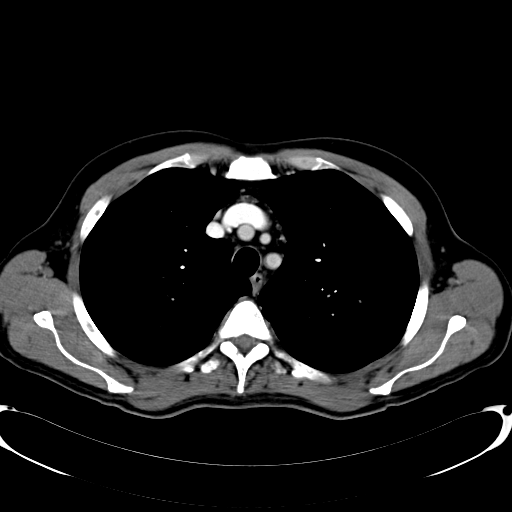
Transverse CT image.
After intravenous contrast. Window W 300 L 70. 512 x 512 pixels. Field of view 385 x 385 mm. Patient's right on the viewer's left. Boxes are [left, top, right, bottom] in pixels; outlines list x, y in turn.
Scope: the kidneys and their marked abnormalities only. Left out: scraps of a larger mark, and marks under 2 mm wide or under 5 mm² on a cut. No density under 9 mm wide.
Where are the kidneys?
This slice is about 24 cm above the level of the kidneys and shows no kidney.
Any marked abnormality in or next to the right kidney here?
No.
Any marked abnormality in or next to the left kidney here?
No.